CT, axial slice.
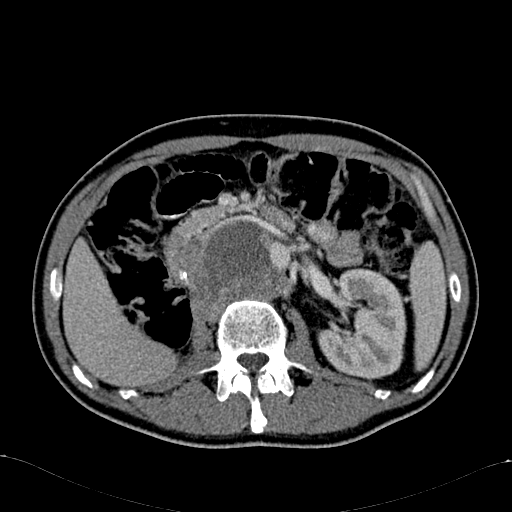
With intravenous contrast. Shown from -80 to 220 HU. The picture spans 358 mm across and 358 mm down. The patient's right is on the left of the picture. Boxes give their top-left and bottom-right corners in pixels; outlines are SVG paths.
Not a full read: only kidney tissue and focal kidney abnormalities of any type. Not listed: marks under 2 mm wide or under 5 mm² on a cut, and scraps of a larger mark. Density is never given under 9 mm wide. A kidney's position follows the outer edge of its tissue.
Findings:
The right kidney is absent. Left kidney tissue: outline M355 269L372 270L373 272L379 273L380 275L386 277L390 282H392L395 285L398 289L399 294L402 296L406 320L405 343L403 344V358L402 362L400 363L399 369L392 375L384 376L383 378L366 379L359 378L358 376L346 375L345 373L339 372L323 355L322 350L320 349L319 340L317 339V333L319 332V330L326 329L338 330L339 332H346L350 336H353L356 329V313L358 312V309L361 306L366 305V303L361 302L360 300L349 301L343 299L340 296L339 279L343 273L347 272L348 270Z, cut through its mid portion.
No focal lesion is recorded in the left kidney on this cut.